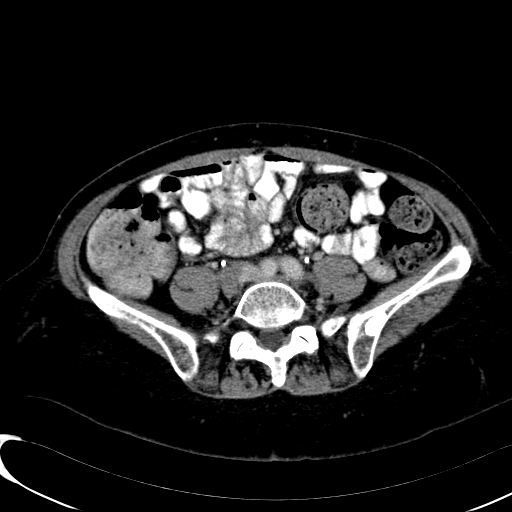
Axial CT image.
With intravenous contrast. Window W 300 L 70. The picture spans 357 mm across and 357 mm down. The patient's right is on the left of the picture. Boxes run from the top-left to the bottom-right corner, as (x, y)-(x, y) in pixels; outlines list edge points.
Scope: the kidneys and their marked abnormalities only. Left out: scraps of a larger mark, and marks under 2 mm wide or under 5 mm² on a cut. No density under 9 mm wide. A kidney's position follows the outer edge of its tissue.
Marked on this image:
This slice is roughly 5 cm below the level of the kidneys and shows no kidney.